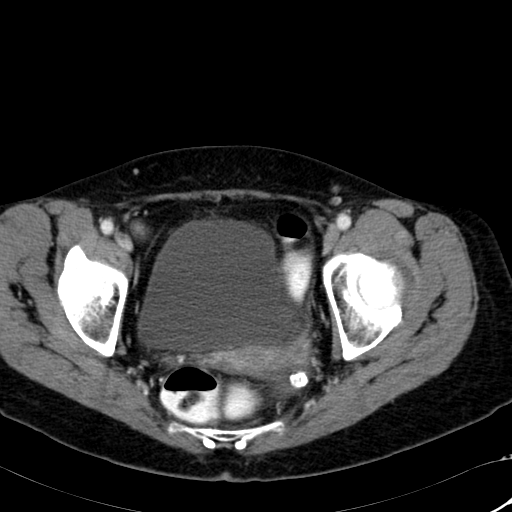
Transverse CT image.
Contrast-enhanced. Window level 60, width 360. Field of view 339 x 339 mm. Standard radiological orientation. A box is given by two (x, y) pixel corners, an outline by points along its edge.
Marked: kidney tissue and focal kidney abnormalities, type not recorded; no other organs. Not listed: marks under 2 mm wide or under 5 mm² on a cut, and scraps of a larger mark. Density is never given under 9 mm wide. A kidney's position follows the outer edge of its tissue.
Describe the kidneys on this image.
This slice is roughly 15 cm below the level of the kidney and shows no kidney.